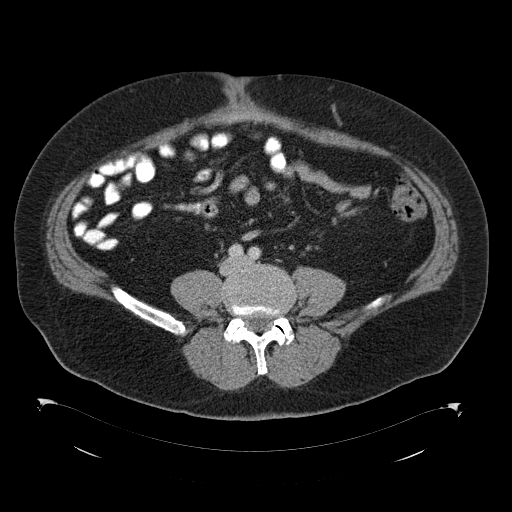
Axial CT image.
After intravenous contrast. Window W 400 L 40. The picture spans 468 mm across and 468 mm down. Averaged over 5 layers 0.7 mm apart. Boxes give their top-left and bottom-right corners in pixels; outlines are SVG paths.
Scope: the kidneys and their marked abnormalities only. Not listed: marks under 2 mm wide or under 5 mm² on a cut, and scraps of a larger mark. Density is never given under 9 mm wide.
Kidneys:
The slice lies below the level of the kidneys, by about 5 cm; no kidney tissue is cut.